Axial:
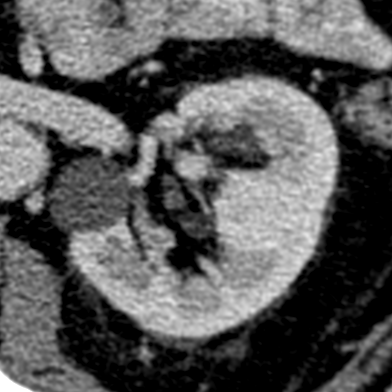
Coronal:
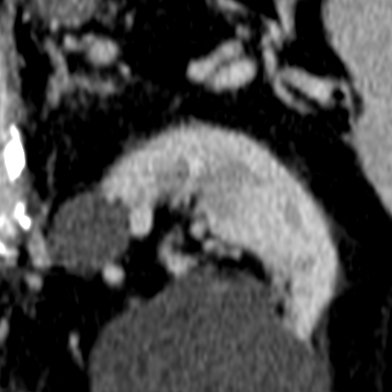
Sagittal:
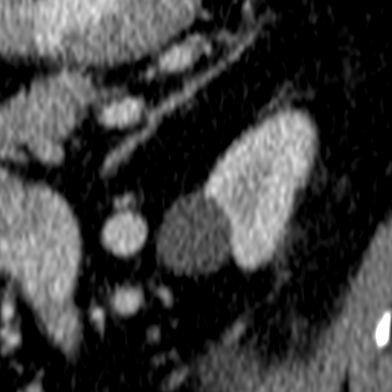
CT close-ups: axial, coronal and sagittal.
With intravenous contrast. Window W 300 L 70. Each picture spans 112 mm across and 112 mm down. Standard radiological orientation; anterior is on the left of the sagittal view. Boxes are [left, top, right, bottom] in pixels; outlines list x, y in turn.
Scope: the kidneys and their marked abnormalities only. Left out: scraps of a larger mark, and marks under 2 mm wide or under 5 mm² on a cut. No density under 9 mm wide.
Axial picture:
Left kidney tissue: outline [249, 75, 264, 75, 294, 87, 305, 98, 308, 98, 326, 119, 329, 130, 335, 140, 335, 179, 332, 182, 329, 205, 303, 266, 291, 284, 262, 310, 220, 334, 209, 334, 206, 337, 165, 337, 162, 334, 156, 334, 135, 322, 105, 298, 105, 295, 82, 272, 82, 269, 76, 263, 70, 237, 80, 232, 103, 232, 106, 229, 112, 229, 124, 221, 137, 241, 143, 256, 160, 273, 174, 279, 182, 279, 199, 273, 205, 267, 208, 267, 219, 246, 219, 233, 222, 228, 222, 215, 225, 209, 222, 199, 225, 180, 231, 174, 248, 171, 263, 165, 265, 163, 265, 149, 262, 143, 246, 130, 234, 130, 231, 127, 187, 127, 178, 115, 178, 99, 187, 90, 205, 81, 230, 81, 234, 78, 245, 78].
| Finding | Site and notes | Size | Density | Location |
|---|---|---|---|---|
| focal lesion, left kidney | medial part | 25 x 24 mm | about 15 HU inside, near water density, lower than the kidney tissue beside it (about 110 HU) | [42, 152, 133, 237] |
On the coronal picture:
Left kidney tissue: outline [191, 120, 259, 141, 295, 174, 303, 189, 323, 214, 324, 222, 333, 241, 334, 277, 326, 303, 312, 330, 311, 343, 294, 335, 281, 322, 275, 312, 276, 306, 268, 301, 266, 294, 271, 290, 267, 286, 267, 273, 257, 259, 256, 254, 253, 251, 242, 250, 234, 245, 227, 245, 222, 239, 216, 222, 201, 211, 193, 198, 140, 198, 127, 208, 113, 198, 99, 196, 103, 182, 119, 165, 126, 152, 154, 136].
| Finding | Site and notes | Size | Density | Location |
|---|---|---|---|---|
| focal lesion, left kidney | medial part | 26 x 24 mm | - | [43, 190, 135, 279] |
| focal lesion, left kidney | cut off by the picture's edge | - | - | outline [204, 267, 212, 267, 220, 274, 229, 277, 241, 273, 256, 286, 271, 288, 267, 296, 271, 302, 276, 304, 275, 310, 282, 322, 331, 362, 334, 391, 90, 391, 90, 360, 100, 331, 115, 316, 122, 313, 132, 299, 153, 297, 160, 292, 167, 292, 171, 289, 169, 285, 171, 282, 186, 272, 196, 271] |
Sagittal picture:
Left kidney tissue: outline [276, 115, 301, 115, 311, 122, 314, 144, 308, 159, 307, 174, 294, 190, 277, 241, 263, 256, 254, 261, 234, 261, 230, 259, 234, 251, 232, 222, 226, 211, 213, 199, 203, 196, 204, 188, 223, 153, 241, 139, 258, 121].
| Finding | Site and notes | Size | Density | Location |
|---|---|---|---|---|
| focal lesion, left kidney | anterior part | 24 x 23 mm | - | [153, 190, 236, 279] |
| focal lesion, left kidney | cut off by the picture's edge | - | - | [195, 334, 262, 391] |
The focal lesion at [42, 152, 133, 237] (axial), [43, 190, 135, 279] (coronal) and [153, 190, 236, 279] (sagittal) is one and the same: left kidney, 25 x 23 x 24 mm (transverse x AP x craniocaudal).